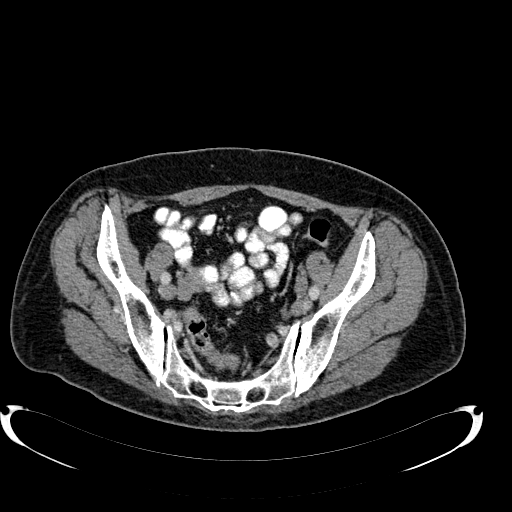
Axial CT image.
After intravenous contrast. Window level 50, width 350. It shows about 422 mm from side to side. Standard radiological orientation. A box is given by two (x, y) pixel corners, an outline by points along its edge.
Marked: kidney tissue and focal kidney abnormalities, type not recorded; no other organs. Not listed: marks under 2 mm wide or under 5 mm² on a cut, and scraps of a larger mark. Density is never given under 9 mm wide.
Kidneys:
This slice is roughly 11 cm below the level of the kidneys and shows no kidney.